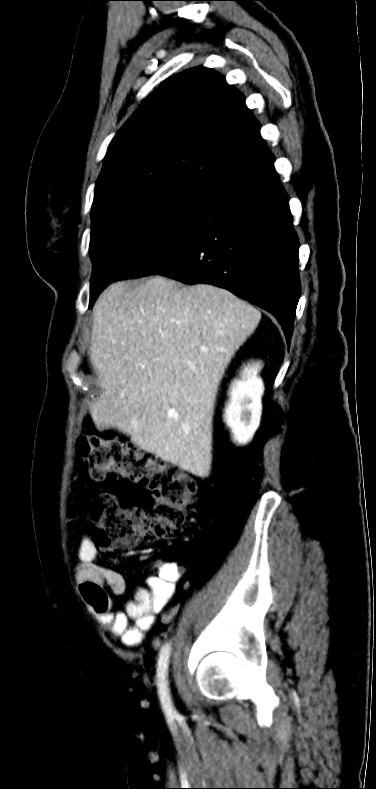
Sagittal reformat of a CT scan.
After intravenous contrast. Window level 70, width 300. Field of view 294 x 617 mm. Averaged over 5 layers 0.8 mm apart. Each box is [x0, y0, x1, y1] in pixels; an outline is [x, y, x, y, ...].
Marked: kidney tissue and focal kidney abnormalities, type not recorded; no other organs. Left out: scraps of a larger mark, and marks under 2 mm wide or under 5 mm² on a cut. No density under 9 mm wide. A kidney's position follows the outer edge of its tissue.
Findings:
Right kidney tissue: [223, 360, 266, 445].